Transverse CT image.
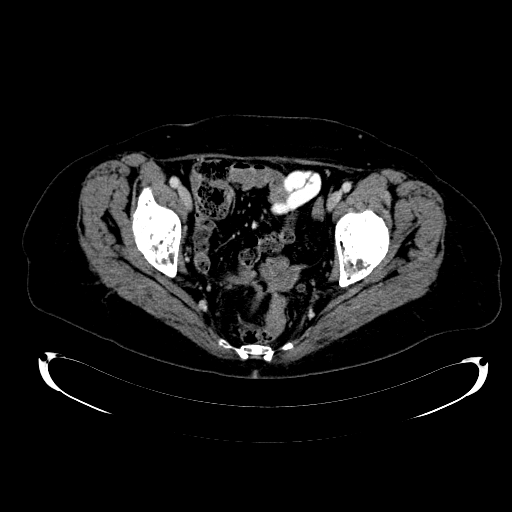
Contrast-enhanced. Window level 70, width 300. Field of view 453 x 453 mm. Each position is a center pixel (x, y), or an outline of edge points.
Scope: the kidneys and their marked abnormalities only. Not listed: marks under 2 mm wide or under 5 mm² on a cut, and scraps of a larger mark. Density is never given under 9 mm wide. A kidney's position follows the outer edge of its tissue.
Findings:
This slice is roughly 12 cm below the level of the kidneys and shows no kidney.